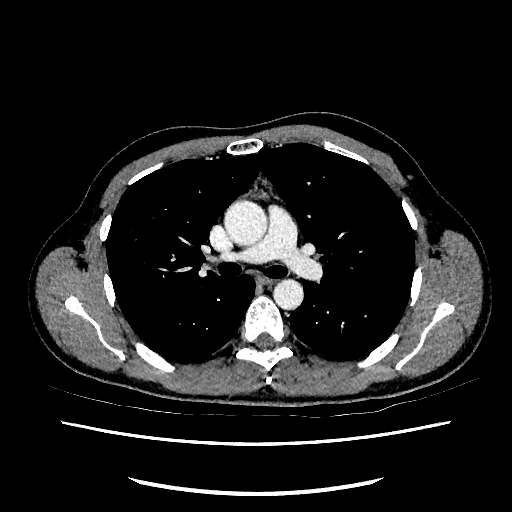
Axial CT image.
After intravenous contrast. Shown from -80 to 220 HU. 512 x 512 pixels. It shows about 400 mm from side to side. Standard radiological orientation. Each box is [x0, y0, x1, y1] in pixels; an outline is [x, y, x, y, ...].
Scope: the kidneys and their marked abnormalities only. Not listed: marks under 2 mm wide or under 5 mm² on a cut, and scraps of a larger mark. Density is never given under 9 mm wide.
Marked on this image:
No kidney is on this slice, which lies roughly 18 cm above the level of the kidneys.